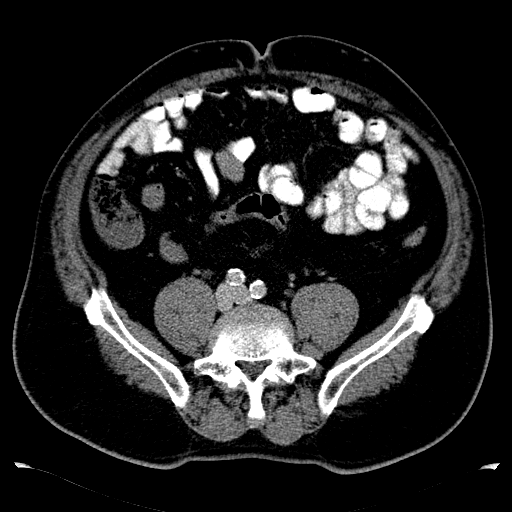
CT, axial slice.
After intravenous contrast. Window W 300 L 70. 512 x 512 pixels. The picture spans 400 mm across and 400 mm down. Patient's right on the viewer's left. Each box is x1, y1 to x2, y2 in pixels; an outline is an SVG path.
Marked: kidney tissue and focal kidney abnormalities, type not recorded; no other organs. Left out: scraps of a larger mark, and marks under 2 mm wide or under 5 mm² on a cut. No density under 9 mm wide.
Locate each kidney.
This slice is about 5 cm below the level of the kidneys and shows no kidney.
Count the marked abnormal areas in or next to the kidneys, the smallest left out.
None.